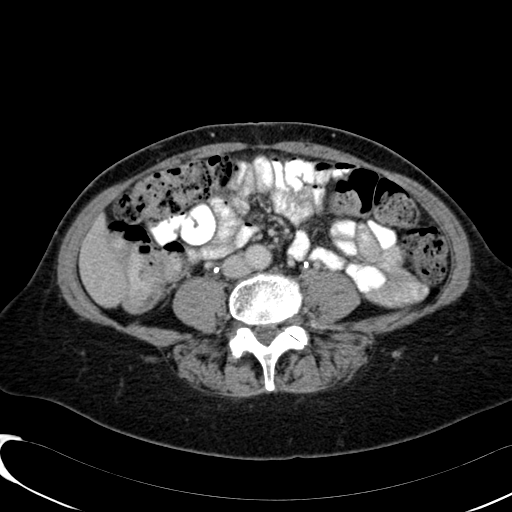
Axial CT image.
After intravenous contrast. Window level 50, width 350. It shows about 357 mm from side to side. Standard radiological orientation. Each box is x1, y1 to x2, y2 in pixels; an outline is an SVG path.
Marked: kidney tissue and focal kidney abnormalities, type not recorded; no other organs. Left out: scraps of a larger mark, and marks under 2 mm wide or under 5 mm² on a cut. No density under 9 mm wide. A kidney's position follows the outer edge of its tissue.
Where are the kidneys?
This slice is less than 3 cm below the level of the kidneys and shows no kidney.
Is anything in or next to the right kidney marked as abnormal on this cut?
No.
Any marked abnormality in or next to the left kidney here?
No.